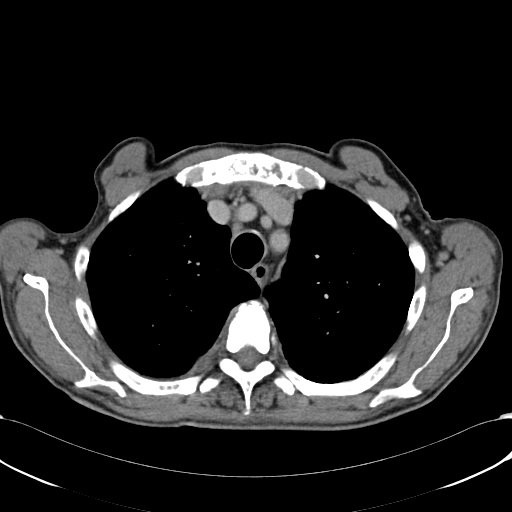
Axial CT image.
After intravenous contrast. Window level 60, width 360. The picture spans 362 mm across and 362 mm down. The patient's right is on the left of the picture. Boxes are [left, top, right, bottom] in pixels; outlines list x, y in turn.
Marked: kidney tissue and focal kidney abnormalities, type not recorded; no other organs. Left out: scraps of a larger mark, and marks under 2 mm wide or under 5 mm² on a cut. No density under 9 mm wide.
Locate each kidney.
No kidney is on this slice, which lies about 23 cm above the level of the kidneys.
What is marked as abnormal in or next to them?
None.